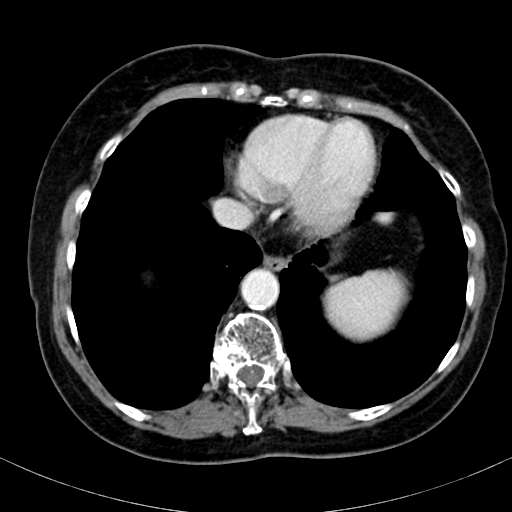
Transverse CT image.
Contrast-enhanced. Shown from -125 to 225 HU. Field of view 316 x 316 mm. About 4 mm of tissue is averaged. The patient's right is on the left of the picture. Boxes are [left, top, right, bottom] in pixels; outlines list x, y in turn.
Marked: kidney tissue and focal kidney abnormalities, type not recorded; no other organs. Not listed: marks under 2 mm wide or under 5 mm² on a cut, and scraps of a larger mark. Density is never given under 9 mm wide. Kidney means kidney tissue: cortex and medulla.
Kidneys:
No kidney is on this slice, which lies less than 3 cm above the level of the kidneys.